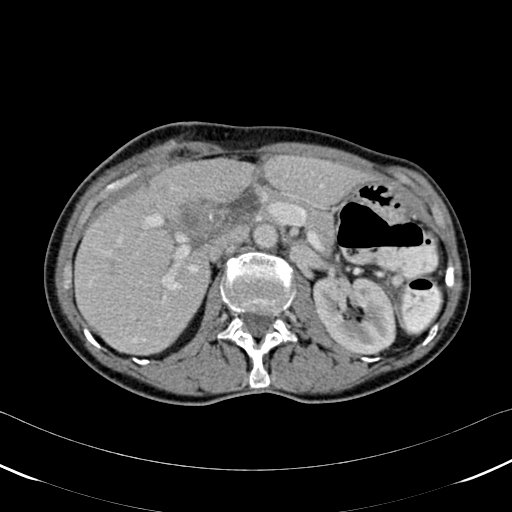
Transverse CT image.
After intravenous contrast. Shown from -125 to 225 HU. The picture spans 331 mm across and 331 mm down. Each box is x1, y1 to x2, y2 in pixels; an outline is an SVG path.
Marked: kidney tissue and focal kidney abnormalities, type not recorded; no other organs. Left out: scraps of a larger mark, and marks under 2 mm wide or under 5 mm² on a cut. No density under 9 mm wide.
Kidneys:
The right kidney ends at about this level. Left kidney tissue: outline M322 279H330L339 282H345L349 279H366L376 284L385 293L393 312L395 334L390 343L379 351L368 354H355L338 344L328 332L315 304L314 285L317 281Z.
The left kidney shows no marked focal lesion here.